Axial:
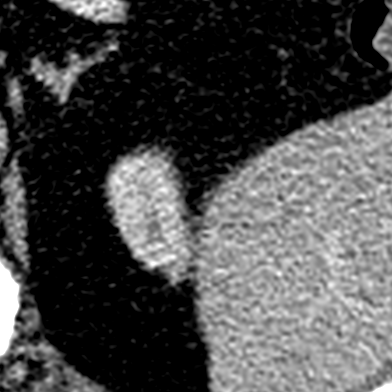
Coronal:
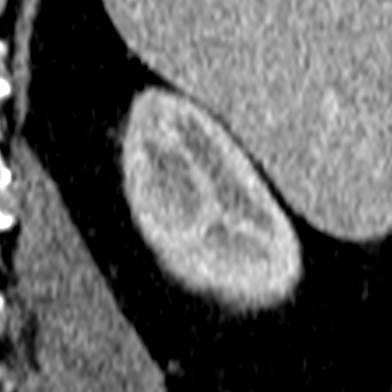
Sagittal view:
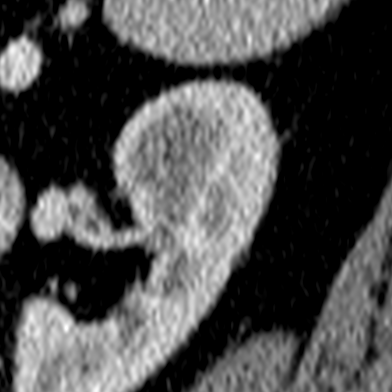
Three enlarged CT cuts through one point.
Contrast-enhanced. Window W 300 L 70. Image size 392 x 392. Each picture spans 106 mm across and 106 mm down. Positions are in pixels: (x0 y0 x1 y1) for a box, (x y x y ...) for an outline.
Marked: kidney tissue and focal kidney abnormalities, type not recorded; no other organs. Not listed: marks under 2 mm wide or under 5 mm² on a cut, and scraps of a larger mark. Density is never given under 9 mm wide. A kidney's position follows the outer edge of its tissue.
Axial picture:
Left kidney (101 145 193 287), cut through its upper pole.
The left kidney shows no marked focal abnormality here.
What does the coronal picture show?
Left kidney (118 84 303 308).
No focal abnormality is marked in the left kidney on this image.
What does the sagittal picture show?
The left renal parenchyma is at (10 71 284 391) (partly outside the picture).
No focal abnormality is marked in the left kidney on this image.